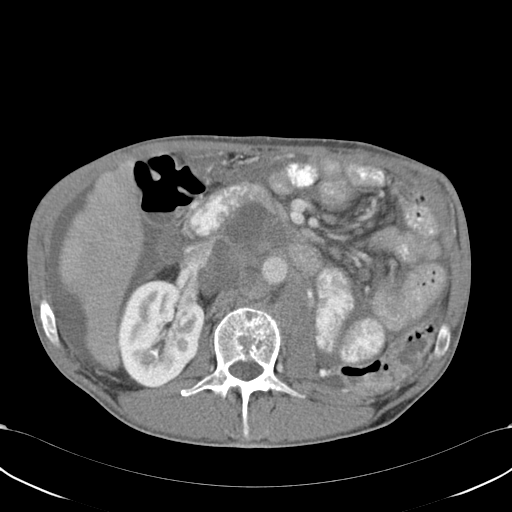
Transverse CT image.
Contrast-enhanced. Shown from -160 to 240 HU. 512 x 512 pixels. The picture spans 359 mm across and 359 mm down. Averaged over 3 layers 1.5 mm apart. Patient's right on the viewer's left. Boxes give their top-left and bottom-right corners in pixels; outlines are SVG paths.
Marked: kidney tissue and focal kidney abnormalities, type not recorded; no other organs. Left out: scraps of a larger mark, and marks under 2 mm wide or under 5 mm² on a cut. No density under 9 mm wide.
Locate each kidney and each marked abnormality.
Right kidney tissue: outline M155 281L167 282L168 284H173L175 287H177L179 291L178 292L180 299L184 304H197L201 308V310H203L204 323L202 325L200 339L198 340L197 352L195 353L194 357L181 370L180 374L171 381L166 382L165 384H162L158 387H145V385H142L135 381L133 378H131L126 368L124 367L123 356L121 355L120 346L118 345V335L120 334L121 322L123 321L124 312L126 311V307L131 295L143 285Z. The left renal fossa holds no kidney.
No focal abnormality is recorded in the right kidney on this cut.